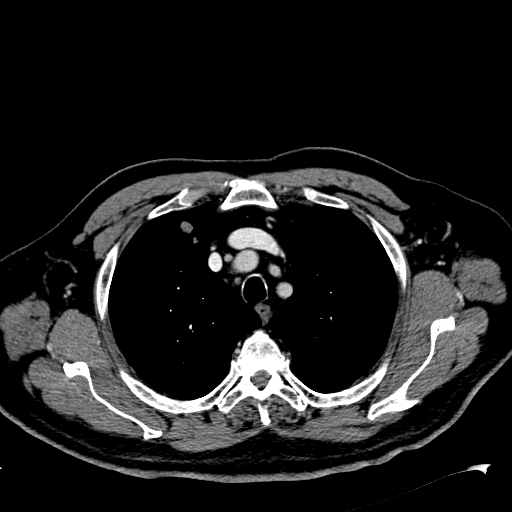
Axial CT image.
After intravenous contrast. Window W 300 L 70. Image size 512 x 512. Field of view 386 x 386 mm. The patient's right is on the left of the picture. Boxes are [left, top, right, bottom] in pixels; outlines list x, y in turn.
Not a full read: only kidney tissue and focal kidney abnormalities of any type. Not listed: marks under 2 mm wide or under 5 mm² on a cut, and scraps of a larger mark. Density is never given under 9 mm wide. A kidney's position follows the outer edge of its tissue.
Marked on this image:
The slice lies above the level of the kidney, by about 26 cm; no kidney tissue is cut.